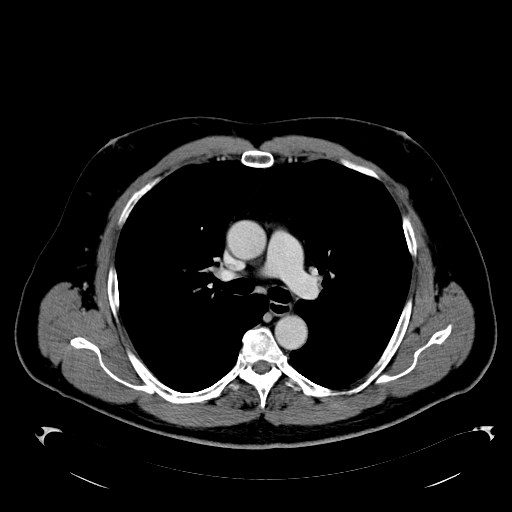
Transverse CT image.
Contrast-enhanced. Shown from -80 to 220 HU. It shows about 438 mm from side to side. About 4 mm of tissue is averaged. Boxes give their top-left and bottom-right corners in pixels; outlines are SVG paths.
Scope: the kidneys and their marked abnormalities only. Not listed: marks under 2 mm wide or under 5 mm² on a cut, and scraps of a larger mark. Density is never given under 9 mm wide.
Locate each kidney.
This slice is about 18 cm above the level of the kidneys and shows no kidney.
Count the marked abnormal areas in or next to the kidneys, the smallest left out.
None.